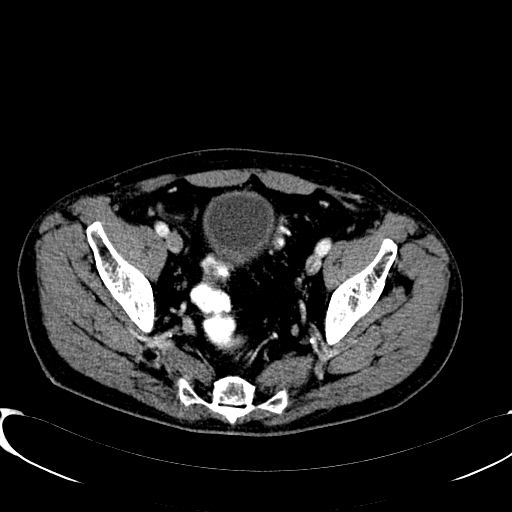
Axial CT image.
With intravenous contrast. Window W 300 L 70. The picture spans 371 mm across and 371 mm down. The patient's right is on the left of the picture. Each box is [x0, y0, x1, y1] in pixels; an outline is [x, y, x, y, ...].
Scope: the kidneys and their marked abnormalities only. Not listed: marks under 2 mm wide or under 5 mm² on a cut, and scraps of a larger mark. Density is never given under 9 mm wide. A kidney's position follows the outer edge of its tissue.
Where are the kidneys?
No kidney is on this slice, which lies roughly 13 cm below the level of the kidneys.
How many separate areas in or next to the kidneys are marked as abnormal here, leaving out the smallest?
None.